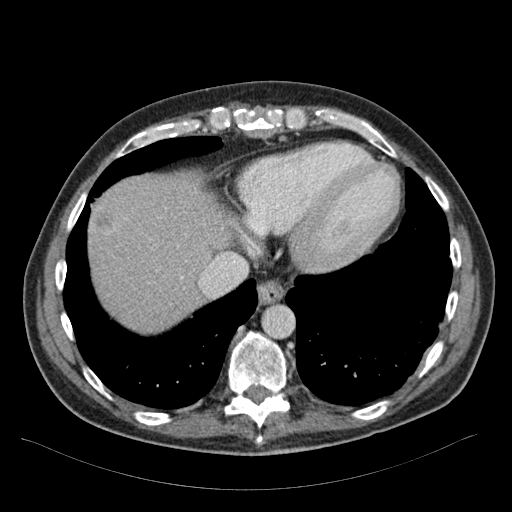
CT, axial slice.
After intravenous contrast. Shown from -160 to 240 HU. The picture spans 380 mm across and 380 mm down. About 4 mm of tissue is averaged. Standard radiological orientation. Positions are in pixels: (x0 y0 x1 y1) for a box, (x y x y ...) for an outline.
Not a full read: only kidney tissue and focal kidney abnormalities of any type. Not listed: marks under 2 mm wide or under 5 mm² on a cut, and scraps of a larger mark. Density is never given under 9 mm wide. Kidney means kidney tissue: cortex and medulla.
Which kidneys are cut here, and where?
This slice is about 6 cm above the level of the kidneys and shows no kidney.
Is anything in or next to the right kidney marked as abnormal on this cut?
No.
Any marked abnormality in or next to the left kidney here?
No.